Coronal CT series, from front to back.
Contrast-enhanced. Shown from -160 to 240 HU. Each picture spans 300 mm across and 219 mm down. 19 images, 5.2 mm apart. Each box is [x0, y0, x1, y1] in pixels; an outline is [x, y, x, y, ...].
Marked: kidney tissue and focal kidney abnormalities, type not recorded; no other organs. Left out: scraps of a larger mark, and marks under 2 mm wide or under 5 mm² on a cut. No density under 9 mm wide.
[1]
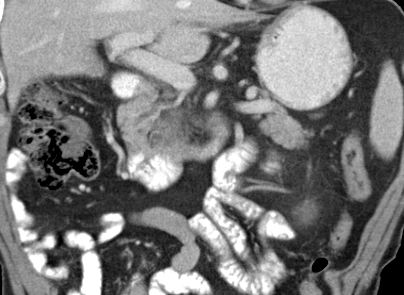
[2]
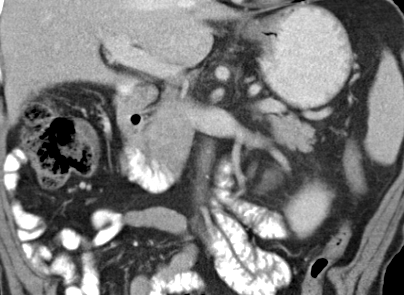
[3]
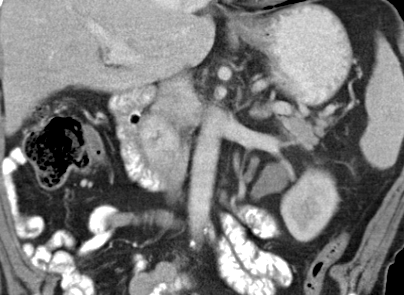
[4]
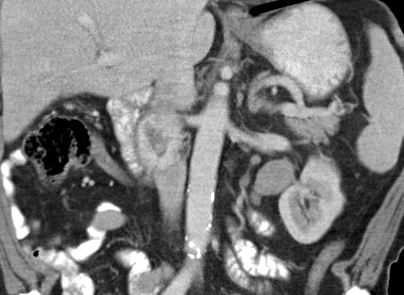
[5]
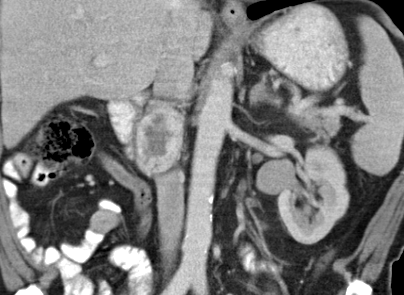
The left kidney comes into view on image 2. Right kidney: first seen on image 2. No focal abnormality is marked on images 1 to 5.
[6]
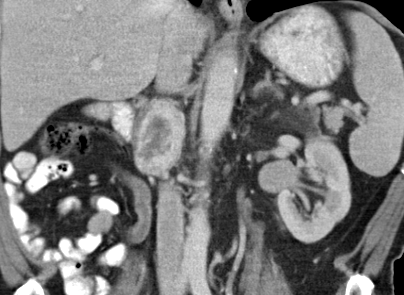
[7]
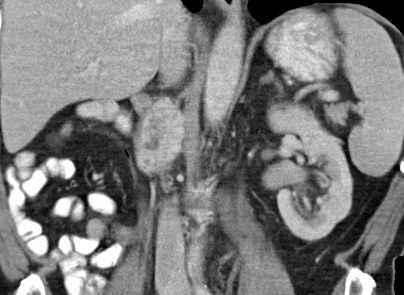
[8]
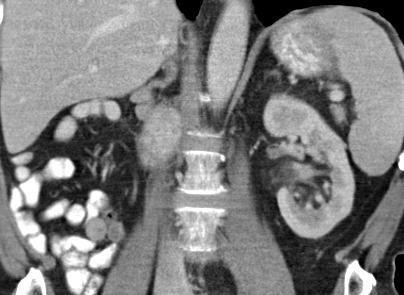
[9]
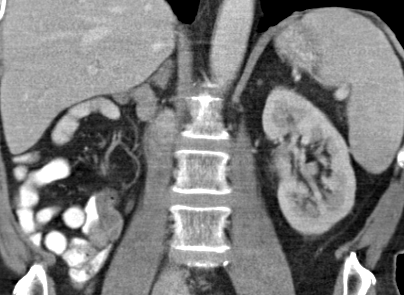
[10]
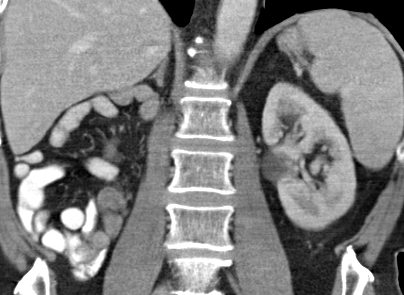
On image 10, left kidney outline [283, 83, 301, 89, 329, 114, 337, 127, 344, 135, 349, 145, 355, 169, 356, 192, 352, 206, 339, 219, 324, 229, 317, 231, 304, 229, 295, 224, 290, 219, 283, 207, 278, 191, 273, 183, 286, 177, 290, 171, 287, 163, 281, 153, 277, 150, 271, 149, 271, 147, 265, 142, 263, 133, 263, 114, 267, 103, 268, 95, 271, 89, 276, 85]. The left kidney shows a focal abnormality that goes on past image 10. The right kidney ends on image 9.
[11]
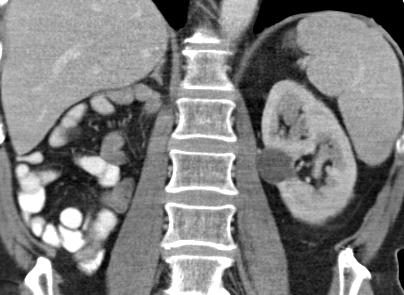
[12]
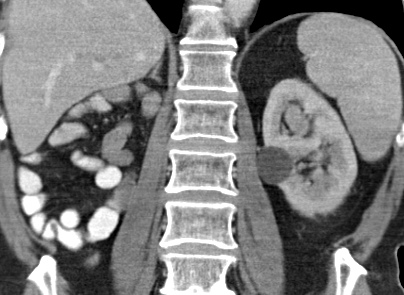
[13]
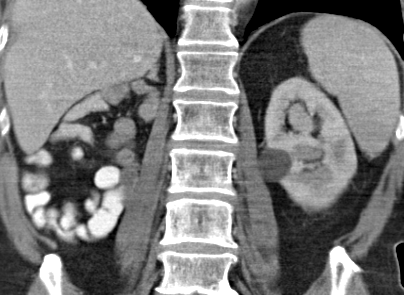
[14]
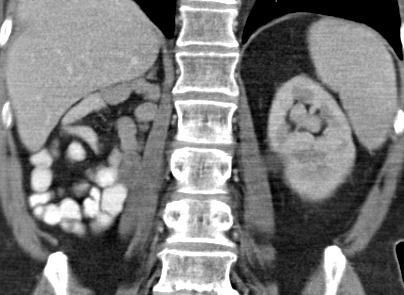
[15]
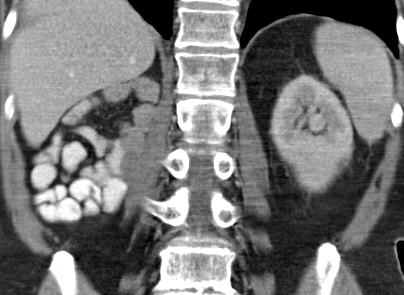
On image 14, left kidney outline [300, 75, 308, 77, 321, 86, 330, 95, 344, 114, 352, 130, 352, 138, 355, 148, 353, 167, 341, 186, 331, 196, 322, 201, 308, 200, 291, 188, 282, 174, 287, 162, 279, 155, 274, 153, 271, 149, 269, 140, 269, 119, 275, 96, 278, 90, 283, 85, 295, 76]. 3.0 x 2.7 cm focal abnormality of the left kidney, medial middle third, seen from image 9 to 14; on image 12 it is at outline [264, 146, 279, 147, 287, 151, 293, 160, 292, 175, 285, 181, 280, 183, 266, 182, 257, 174, 254, 159]; mean about -20 HU, darker than the nearby kidney tissue (about 80 HU).
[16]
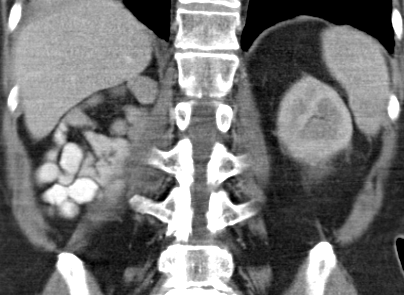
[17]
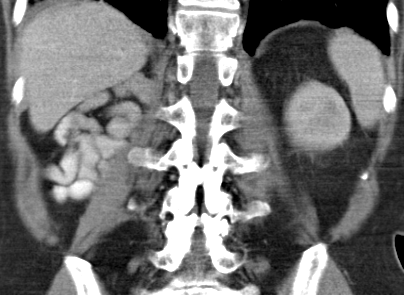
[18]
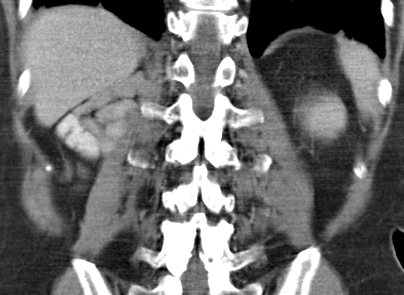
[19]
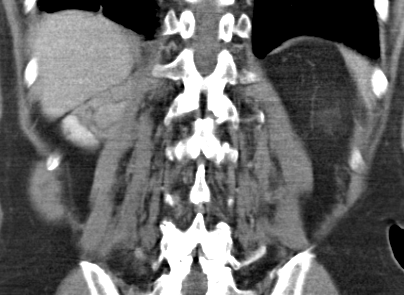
Image 17: left kidney [284, 80, 353, 151]. Images 16 to 19: no focal abnormality recorded. The left kidney ends on image 18.
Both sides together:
Right kidney: no marked focal abnormalities; the outlined structure lies near the midline and may not be kidney.
Left kidney: about 14 cm long, about 240 mL of kidney tissue, one marked focal abnormality.